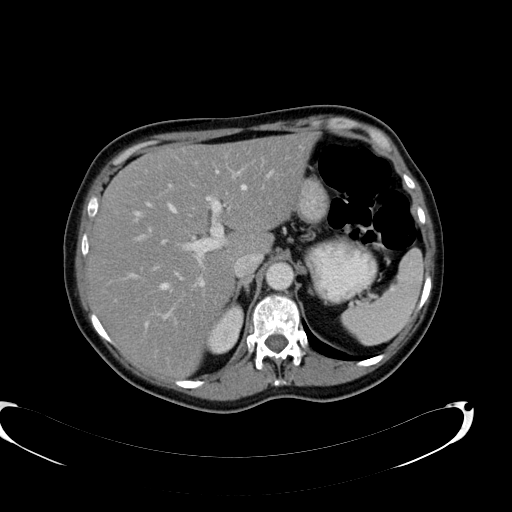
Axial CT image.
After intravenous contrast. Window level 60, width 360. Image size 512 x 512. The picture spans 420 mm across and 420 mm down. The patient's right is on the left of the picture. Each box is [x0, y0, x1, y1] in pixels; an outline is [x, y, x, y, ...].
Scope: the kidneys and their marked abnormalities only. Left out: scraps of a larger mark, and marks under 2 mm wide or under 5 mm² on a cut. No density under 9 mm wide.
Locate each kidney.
Right kidney [206, 304, 245, 355]; the slice crosses its upper pole. This cut lies at the very end of the left kidney.
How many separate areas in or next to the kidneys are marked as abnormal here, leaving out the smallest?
None.
No focal abnormality is marked in the right kidney on this image.